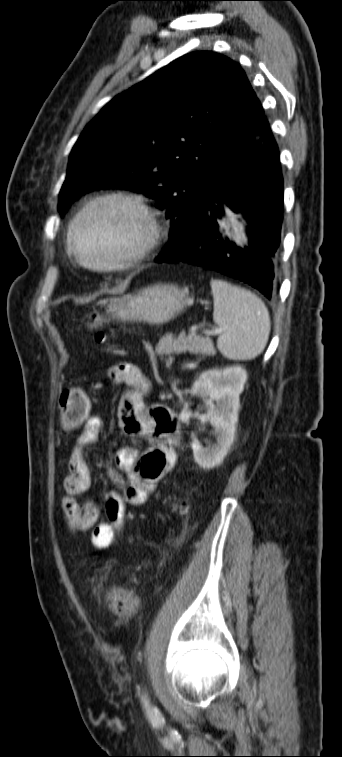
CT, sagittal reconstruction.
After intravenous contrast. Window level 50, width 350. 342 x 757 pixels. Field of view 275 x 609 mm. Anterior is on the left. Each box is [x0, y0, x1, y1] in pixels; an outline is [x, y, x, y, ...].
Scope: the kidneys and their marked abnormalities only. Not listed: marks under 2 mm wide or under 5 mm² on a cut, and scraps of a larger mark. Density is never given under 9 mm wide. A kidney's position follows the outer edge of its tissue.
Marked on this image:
Left kidney tissue: [188, 363, 249, 472].
Abnormality of the left kidney, at [228, 408, 233, 413]; smaller than 5 mm in this plane.